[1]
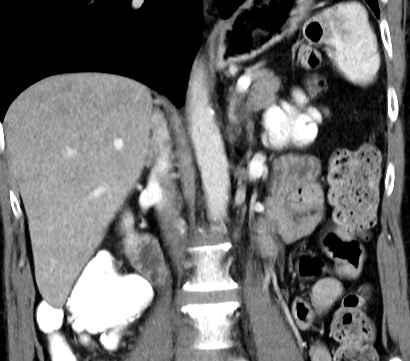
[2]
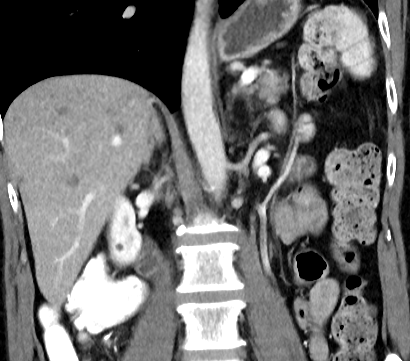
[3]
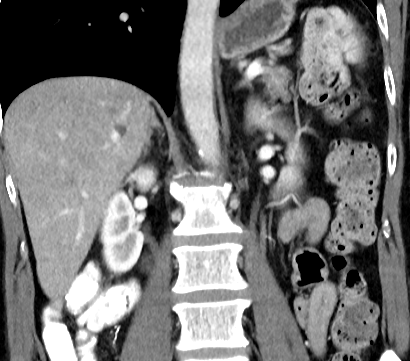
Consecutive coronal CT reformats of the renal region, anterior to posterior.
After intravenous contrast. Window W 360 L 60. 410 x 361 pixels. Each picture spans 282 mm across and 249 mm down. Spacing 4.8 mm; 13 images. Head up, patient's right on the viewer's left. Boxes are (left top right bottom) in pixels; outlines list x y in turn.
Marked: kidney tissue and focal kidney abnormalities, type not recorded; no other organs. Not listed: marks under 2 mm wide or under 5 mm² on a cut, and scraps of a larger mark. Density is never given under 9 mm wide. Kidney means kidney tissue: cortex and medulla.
Right kidney: first seen on image 2. Left kidney: first seen on image 3. Image 2: right kidney (107 197 143 269). 5 by 5 mm focal lesion of the right kidney, anterior lower third, on image 2 at (115 242 124 251).
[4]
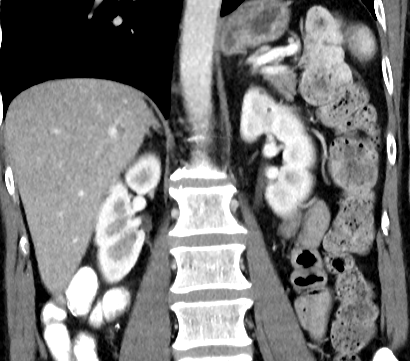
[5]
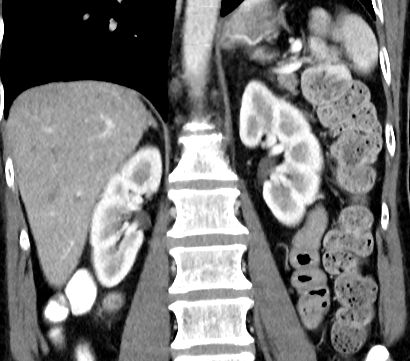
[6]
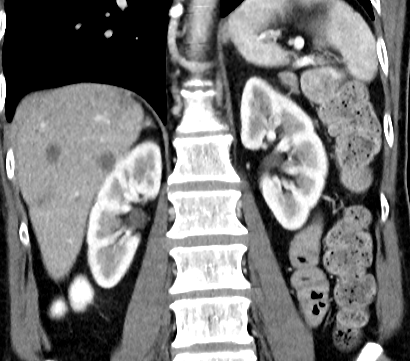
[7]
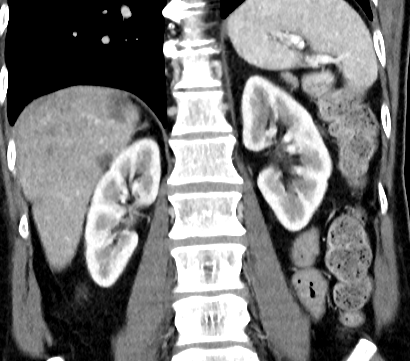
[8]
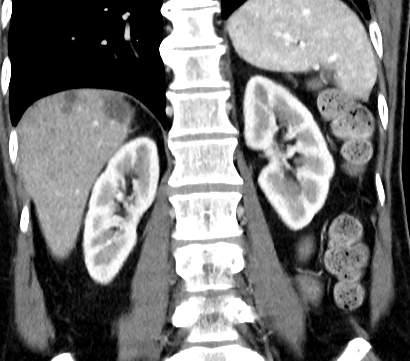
On image 5, right kidney (89 146 164 290) and left kidney (238 79 324 228). Focal lesion of the left kidney, anterior upper third, 7 by 4 mm, on image 4 at (266 107 272 114). The left kidney has a focal lesion of 5 by 3 mm, anterior upper third, seen on image 4, (259 89 265 96).
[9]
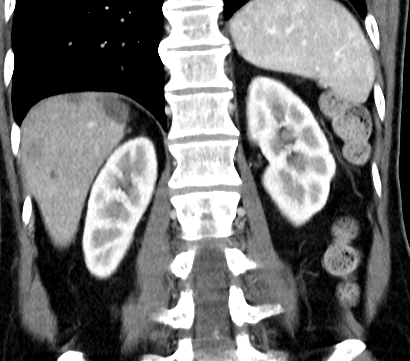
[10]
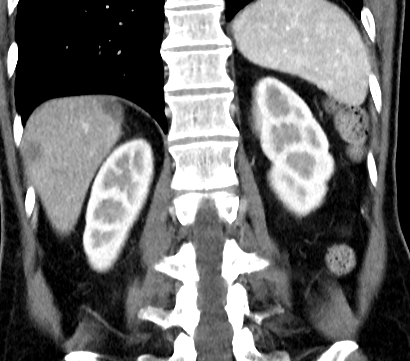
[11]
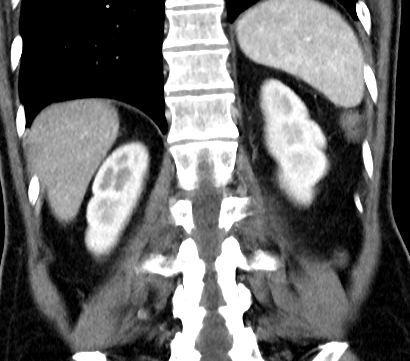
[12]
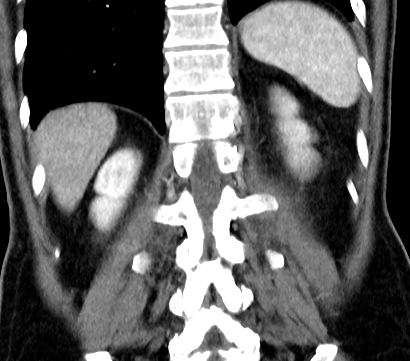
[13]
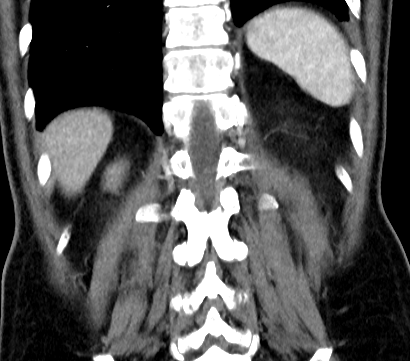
Image 12: right kidney (90 149 140 230) and left kidney (271 88 318 174). Images 9 to 13: no focal lesion recorded. Left kidney: last seen on image 12. Right kidney: last seen on image 12.
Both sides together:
Right kidney: about 11 cm long, about 120 mL of kidney tissue, one marked focal lesion seen on these images.
The left kidney measures about 11 cm from pole to pole (tissue volume about 130 mL), with two marked focal lesions seen on these images.